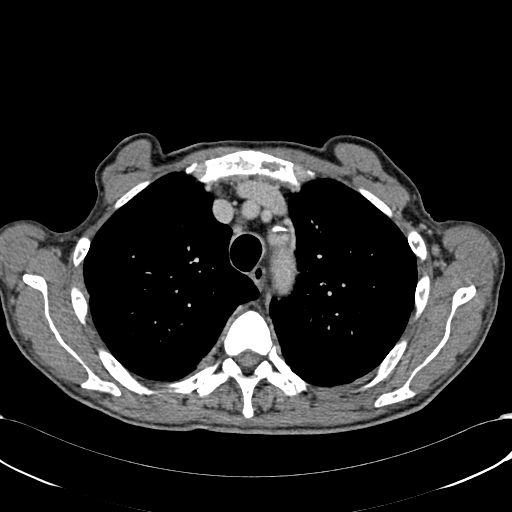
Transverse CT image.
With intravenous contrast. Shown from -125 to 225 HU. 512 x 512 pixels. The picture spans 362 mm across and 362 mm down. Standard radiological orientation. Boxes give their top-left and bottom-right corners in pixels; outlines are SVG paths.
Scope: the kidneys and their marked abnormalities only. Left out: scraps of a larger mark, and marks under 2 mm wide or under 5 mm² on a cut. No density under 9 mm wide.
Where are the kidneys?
No kidney is on this slice, which lies about 22 cm above the level of the kidneys.
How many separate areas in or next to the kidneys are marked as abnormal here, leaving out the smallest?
None.